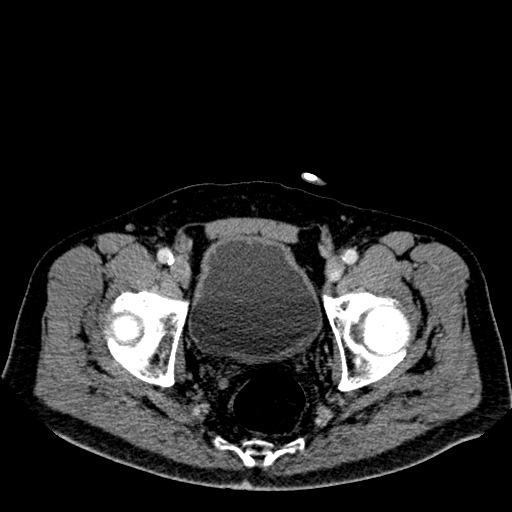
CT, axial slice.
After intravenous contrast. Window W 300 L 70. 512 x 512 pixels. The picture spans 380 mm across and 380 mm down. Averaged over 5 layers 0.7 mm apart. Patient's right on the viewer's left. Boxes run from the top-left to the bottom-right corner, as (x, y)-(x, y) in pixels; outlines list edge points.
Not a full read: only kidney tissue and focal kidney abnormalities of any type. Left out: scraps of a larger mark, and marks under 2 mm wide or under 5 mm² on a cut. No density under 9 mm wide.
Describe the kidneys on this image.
This slice is about 14 cm below the level of the kidney and shows no kidney.